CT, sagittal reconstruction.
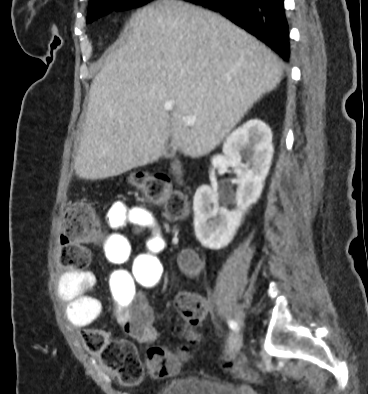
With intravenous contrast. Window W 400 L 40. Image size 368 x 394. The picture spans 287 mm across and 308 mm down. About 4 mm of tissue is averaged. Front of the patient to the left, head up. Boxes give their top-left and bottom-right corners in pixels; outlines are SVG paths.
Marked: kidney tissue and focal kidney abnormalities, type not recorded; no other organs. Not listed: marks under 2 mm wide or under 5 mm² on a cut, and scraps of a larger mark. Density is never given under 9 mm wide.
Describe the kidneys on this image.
Right kidney tissue: x1=191 y1=116 x2=276 y2=252.
No focal abnormality is marked in the right kidney on this image.